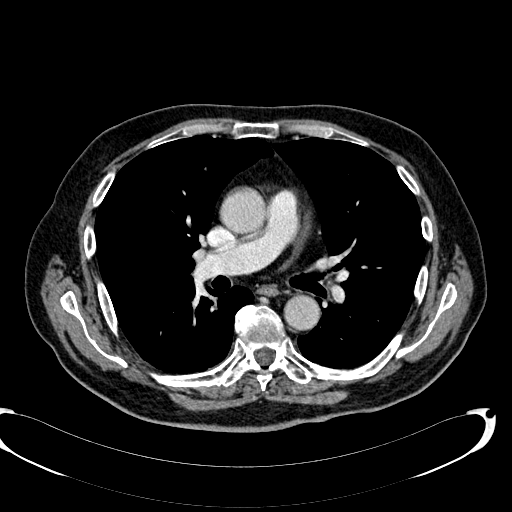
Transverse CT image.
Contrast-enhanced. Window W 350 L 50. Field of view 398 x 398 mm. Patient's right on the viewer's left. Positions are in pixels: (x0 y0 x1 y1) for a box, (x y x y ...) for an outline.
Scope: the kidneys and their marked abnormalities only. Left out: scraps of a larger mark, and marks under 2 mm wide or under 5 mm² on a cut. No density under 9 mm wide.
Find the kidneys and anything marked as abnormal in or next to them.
No kidney is on this slice, which lies roughly 14 cm above the level of the kidneys.